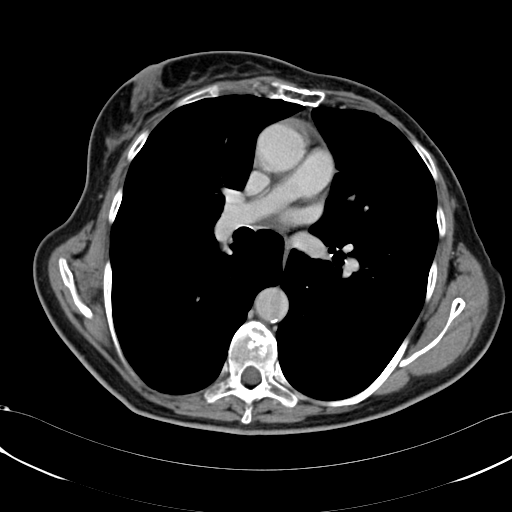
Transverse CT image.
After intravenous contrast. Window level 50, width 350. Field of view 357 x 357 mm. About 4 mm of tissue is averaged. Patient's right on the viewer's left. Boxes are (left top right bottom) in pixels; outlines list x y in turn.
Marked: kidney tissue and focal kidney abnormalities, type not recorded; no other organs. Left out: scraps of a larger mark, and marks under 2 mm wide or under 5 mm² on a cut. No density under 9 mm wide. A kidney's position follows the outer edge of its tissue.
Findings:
No kidney is on this slice, which lies roughly 16 cm above the level of the kidneys.